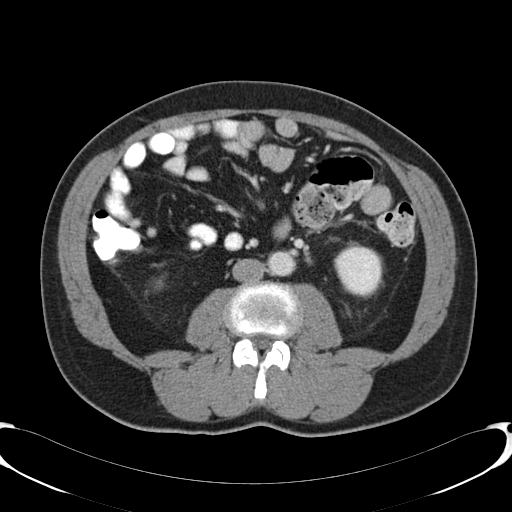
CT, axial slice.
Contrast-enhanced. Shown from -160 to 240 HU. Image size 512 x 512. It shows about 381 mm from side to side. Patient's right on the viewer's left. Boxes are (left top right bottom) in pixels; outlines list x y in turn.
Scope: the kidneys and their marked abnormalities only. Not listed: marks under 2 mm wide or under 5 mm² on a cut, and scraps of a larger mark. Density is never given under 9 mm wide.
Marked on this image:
The right kidney ends at about this level. Left kidney tissue: outline (353 248 364 248 372 251 377 256 380 262 381 280 378 286 368 294 356 294 350 291 341 281 337 270 337 260 339 256 343 252); the slice crosses its lower third.
No focal abnormality is recorded in the left kidney on this cut.